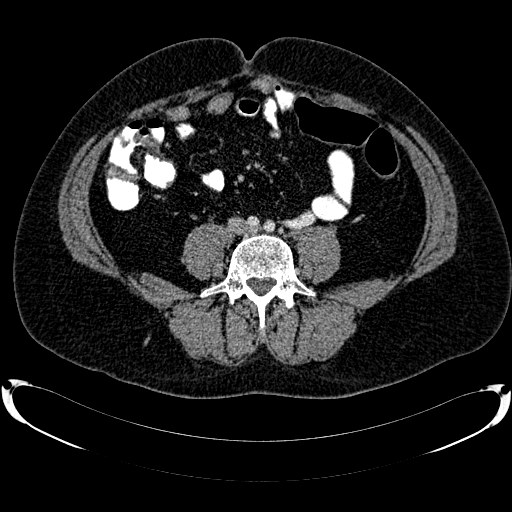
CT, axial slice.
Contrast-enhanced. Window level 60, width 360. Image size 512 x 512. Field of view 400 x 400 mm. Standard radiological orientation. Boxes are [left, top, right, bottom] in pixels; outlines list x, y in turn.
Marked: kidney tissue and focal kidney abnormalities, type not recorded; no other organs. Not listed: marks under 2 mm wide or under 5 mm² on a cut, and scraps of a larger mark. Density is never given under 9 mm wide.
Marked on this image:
This slice is roughly 3 cm below the level of the kidneys and shows no kidney.